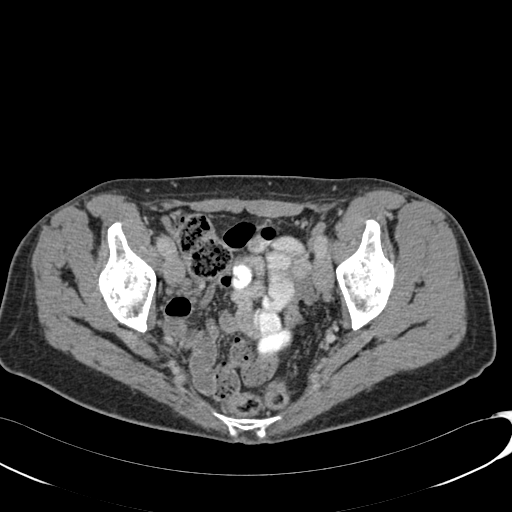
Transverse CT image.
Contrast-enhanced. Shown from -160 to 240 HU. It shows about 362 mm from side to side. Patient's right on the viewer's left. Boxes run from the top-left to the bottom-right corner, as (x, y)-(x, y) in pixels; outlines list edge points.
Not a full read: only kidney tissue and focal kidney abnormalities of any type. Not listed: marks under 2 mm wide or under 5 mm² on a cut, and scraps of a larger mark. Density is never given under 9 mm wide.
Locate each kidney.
The slice lies below the level of the kidneys, by roughly 16 cm; no kidney tissue is cut.
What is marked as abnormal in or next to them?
None.